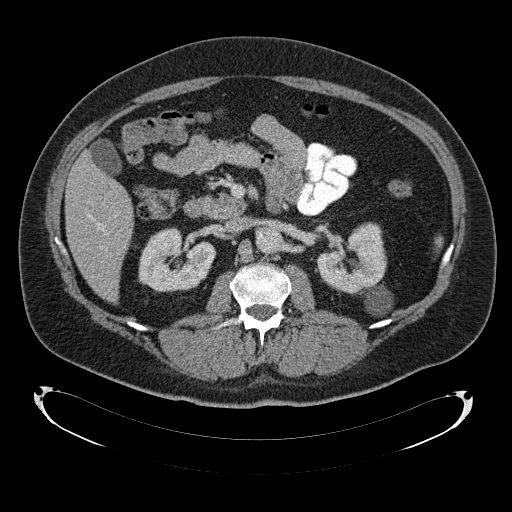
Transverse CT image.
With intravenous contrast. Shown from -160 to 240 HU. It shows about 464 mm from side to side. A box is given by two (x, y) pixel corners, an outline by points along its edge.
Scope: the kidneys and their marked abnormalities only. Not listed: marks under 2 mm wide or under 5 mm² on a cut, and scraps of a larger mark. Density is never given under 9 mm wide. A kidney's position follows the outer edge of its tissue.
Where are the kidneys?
Right kidney tissue: (138, 227)-(217, 294). Left kidney tissue: outline (364, 223) (373, 223) (380, 229) (387, 255) (387, 265) (385, 272) (378, 283) (374, 286) (364, 287) (361, 291) (355, 294) (349, 294) (326, 283) (321, 277) (317, 263) (319, 257) (323, 253) (328, 251) (338, 251) (342, 254) (342, 260) (339, 265) (341, 268) (345, 269) (348, 272) (352, 272) (354, 269) (356, 269) (360, 263) (359, 257) (354, 250) (349, 250) (349, 237) (356, 228).
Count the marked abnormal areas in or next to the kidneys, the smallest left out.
One.
28 x 26 mm abnormality of the left kidney, posterolateral part, outline (376, 285) (378, 286) (383, 285) (392, 294) (393, 297) (391, 306) (392, 307) (386, 314) (382, 316) (373, 315) (370, 313) (367, 310) (365, 305) (366, 300) (365, 295) (367, 293) (368, 289) (371, 286); average density 0 HU, close to water in density.
No focal abnormality is marked in the right kidney on this image.